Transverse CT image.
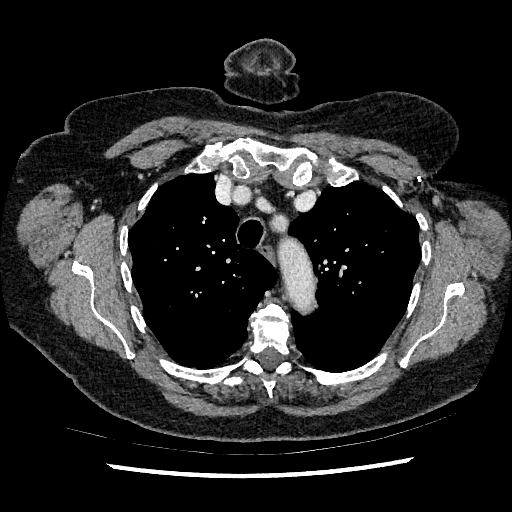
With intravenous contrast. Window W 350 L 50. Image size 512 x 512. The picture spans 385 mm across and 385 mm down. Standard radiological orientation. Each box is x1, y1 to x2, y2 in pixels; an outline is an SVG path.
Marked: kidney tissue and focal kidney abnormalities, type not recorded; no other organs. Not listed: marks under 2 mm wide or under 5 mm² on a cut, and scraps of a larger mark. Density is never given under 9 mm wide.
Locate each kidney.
No kidney is on this slice, which lies about 15 cm above the level of the kidneys.
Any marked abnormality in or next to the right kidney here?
No.
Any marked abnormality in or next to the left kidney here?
No.